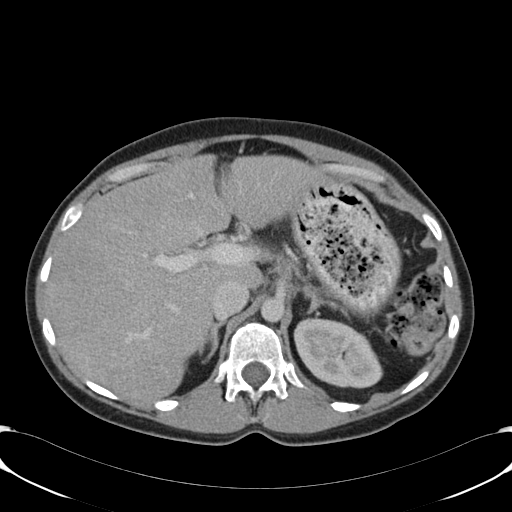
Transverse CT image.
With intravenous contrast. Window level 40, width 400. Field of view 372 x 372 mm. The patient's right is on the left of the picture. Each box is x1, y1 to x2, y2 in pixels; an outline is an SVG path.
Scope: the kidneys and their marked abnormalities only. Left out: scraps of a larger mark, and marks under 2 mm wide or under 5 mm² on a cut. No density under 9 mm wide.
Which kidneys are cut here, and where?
The right kidney is not seen on this cut. The left renal parenchyma is at x1=292 y1=318 x2=383 y2=389, at the level of its upper pole.
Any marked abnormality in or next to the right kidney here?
No.
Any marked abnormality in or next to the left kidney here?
No. No abnormality is recorded in the left kidney on this cut.